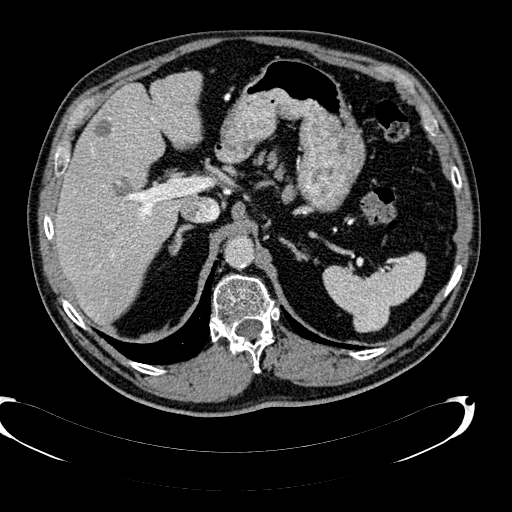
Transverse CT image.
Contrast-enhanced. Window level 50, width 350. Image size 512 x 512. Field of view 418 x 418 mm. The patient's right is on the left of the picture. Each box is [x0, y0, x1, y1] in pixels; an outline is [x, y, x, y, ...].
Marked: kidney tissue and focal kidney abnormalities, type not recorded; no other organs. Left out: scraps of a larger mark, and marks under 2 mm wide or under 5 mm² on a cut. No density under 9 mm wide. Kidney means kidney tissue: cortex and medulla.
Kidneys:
The slice lies above the level of the kidneys, by less than 3 cm; no kidney tissue is cut.